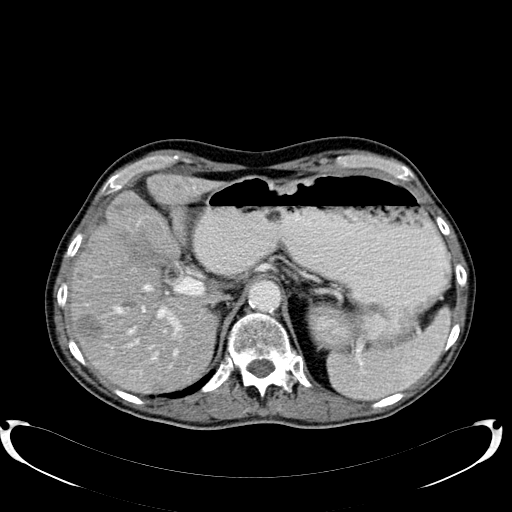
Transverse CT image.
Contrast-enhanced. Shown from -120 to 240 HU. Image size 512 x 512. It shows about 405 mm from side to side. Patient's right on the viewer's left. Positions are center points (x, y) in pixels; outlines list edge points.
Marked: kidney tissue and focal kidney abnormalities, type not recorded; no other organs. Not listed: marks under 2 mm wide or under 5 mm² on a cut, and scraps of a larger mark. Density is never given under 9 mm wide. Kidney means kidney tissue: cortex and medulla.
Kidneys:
No kidney is on this slice, which lies less than 3 cm above the level of the kidney.